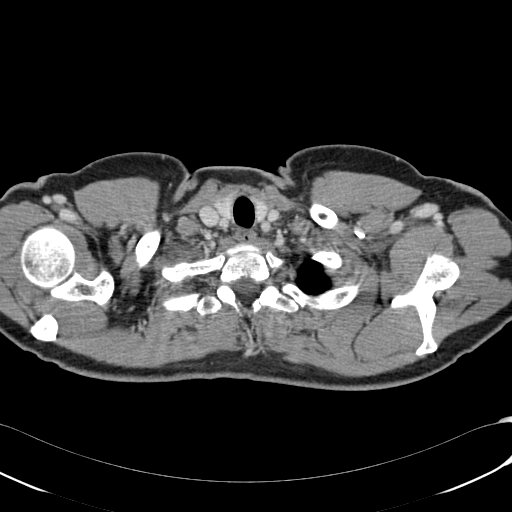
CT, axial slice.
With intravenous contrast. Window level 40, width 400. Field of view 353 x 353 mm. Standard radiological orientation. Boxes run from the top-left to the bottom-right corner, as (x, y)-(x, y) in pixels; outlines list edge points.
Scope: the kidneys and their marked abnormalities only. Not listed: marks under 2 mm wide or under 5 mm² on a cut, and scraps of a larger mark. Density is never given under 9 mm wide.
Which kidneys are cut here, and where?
The slice lies above the level of the kidneys, by roughly 26 cm; no kidney tissue is cut.
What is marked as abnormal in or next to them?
None.